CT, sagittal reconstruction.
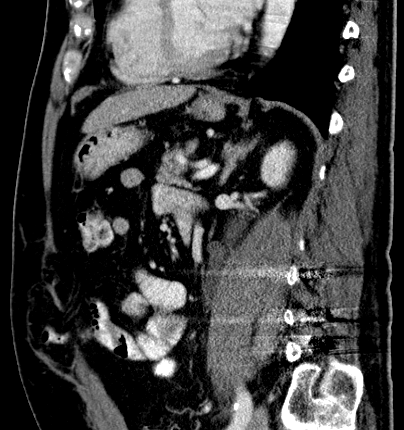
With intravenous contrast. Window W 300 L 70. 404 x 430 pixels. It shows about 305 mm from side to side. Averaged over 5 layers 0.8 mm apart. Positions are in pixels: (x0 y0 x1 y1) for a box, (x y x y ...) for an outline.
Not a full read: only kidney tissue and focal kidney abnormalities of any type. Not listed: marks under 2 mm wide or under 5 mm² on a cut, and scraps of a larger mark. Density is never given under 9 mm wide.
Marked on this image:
Left kidney (259 141 295 187).
No focal lesion is recorded in the left kidney on this cut.